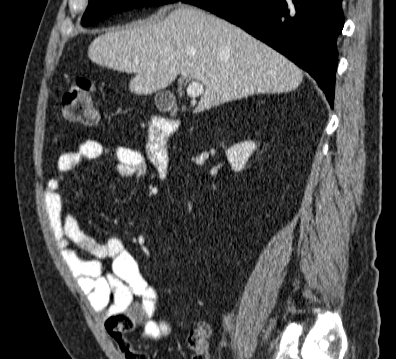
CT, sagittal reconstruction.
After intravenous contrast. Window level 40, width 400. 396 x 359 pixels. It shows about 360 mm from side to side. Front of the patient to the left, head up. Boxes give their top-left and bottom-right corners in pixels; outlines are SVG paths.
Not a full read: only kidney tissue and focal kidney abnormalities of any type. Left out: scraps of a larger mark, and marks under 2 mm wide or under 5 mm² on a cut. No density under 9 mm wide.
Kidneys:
Right kidney tissue: outline M246 140H253L256 142L252 152L253 155L249 156L247 159V163L242 168H243L242 170H233L234 168L228 163L226 154L227 153L226 151L233 145H235L237 143L244 142Z.
No focal abnormality is marked in the right kidney on this image.